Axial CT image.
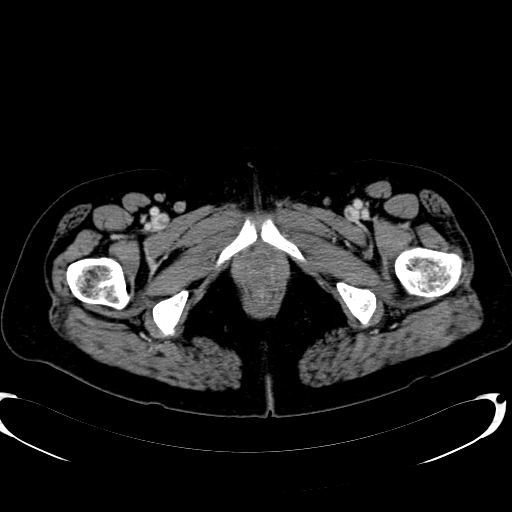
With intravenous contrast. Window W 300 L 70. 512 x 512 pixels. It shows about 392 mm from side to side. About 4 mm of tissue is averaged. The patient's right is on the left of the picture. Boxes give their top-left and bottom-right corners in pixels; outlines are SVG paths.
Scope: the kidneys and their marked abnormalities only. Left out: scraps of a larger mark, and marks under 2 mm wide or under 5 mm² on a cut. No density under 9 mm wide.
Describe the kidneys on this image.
This slice is roughly 21 cm below the level of the kidneys and shows no kidney.